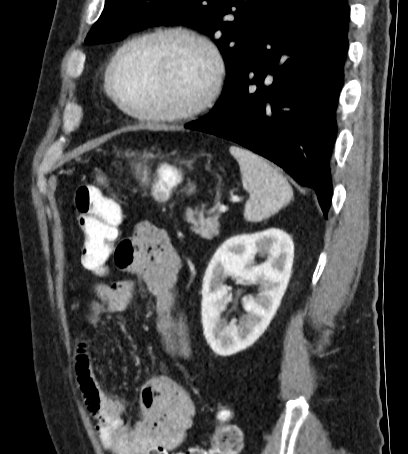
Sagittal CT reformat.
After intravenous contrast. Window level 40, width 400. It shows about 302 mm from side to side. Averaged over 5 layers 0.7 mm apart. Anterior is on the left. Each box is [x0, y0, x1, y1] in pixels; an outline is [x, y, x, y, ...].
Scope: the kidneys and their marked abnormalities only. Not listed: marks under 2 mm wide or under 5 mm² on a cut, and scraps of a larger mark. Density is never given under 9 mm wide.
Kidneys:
The left renal parenchyma is at [200, 226, 296, 359].